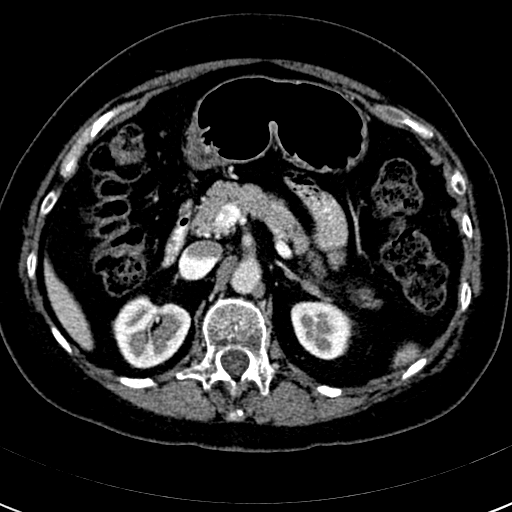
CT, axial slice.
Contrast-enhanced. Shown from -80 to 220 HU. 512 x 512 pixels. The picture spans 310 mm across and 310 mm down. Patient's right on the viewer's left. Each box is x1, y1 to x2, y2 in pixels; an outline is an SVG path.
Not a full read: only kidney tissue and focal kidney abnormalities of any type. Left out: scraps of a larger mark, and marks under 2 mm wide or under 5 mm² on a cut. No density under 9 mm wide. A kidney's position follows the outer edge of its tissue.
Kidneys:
Right kidney x1=114 y1=297 x2=193 y2=370, at the level of its upper third. Left kidney tissue: x1=289 y1=300 x2=350 y2=362; the slice crosses its upper third.
No focal abnormality is marked in either kidney on this image.